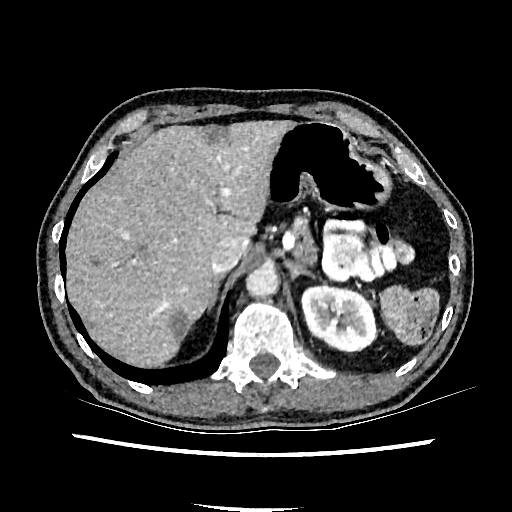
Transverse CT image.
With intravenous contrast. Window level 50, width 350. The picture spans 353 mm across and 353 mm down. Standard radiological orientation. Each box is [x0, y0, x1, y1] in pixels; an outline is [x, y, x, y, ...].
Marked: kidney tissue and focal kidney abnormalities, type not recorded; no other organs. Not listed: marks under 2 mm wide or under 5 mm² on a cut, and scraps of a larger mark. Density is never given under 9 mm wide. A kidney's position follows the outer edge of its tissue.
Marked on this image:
The right kidney is not seen on this cut. Left kidney tissue: outline [315, 286, 332, 286, 338, 287, 339, 289, 351, 290, 352, 292, 361, 294, 367, 300, 368, 304, 371, 307, 371, 311, 373, 312, 374, 321, 376, 322, 376, 338, 368, 347, 360, 351, 344, 352, 338, 350, 337, 348, 331, 347, 330, 345, 326, 344, 322, 339, 312, 334, 309, 327, 307, 326, 305, 311, 303, 310, 302, 296, 306, 289].
The left kidney shows no marked focal abnormality here.